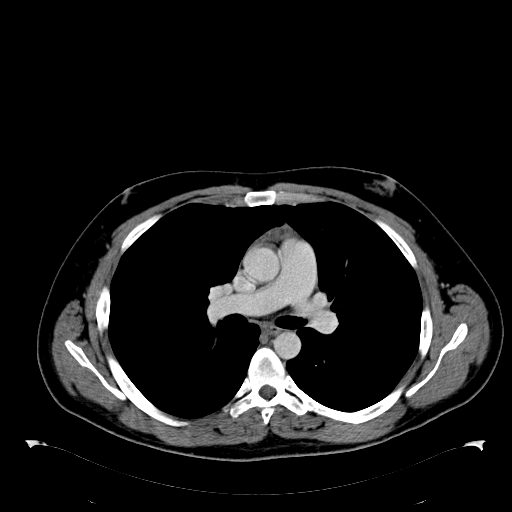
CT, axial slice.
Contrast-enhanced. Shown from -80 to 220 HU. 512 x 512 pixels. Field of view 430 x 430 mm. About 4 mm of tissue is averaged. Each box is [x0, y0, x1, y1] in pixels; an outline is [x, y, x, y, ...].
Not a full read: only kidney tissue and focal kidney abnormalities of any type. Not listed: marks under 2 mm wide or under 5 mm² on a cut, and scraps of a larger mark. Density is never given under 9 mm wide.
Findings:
The slice lies above the level of the kidneys, by about 16 cm; no kidney tissue is cut.